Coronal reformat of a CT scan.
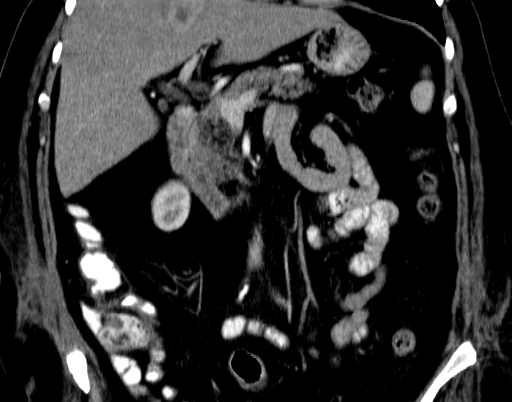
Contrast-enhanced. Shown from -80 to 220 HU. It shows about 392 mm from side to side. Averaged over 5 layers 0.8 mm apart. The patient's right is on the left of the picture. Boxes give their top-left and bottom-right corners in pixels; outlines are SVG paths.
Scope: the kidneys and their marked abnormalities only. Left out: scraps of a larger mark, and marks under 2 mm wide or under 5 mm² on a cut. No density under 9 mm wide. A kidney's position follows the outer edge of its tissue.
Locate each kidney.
Right kidney tissue: outline M171 182H180L188 189L190 196V205L187 221L178 229L171 232H165L156 227L151 213L154 195L161 187Z. No left kidney on this image.
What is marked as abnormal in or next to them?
No focal abnormality is marked in the right kidney on this image.